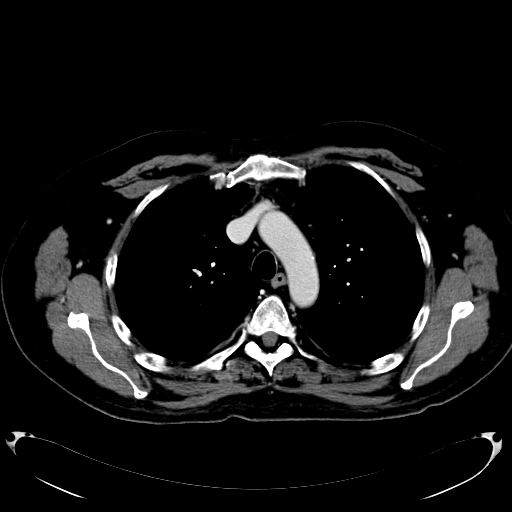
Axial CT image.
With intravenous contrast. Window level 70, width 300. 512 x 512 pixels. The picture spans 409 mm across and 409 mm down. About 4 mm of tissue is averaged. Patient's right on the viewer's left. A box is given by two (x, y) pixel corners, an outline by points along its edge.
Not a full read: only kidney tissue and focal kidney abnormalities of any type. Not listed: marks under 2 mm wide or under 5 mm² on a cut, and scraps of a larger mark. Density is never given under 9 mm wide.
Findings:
No kidney is on this slice, which lies roughly 18 cm above the level of the kidneys.